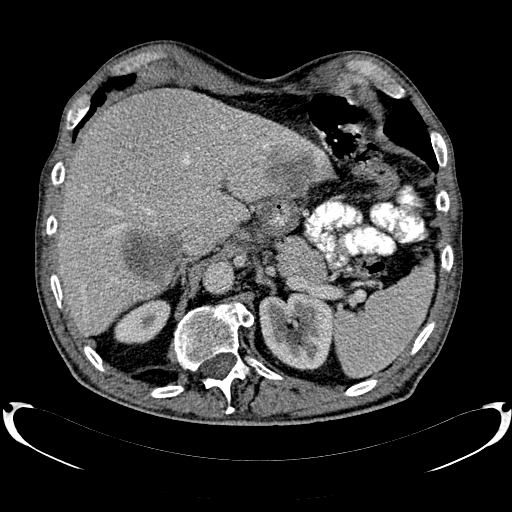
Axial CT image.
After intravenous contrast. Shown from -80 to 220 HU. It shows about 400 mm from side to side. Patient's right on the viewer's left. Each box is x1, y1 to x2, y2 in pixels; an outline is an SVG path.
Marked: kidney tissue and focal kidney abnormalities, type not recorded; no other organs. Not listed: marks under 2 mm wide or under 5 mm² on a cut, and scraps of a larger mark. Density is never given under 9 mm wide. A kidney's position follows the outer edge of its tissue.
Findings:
The right renal parenchyma is at x1=113 y1=300 x2=171 y2=344, cut through its upper pole. Left kidney x1=257 y1=291 x2=335 y2=372.
No lesion is recorded in either kidney on this cut.